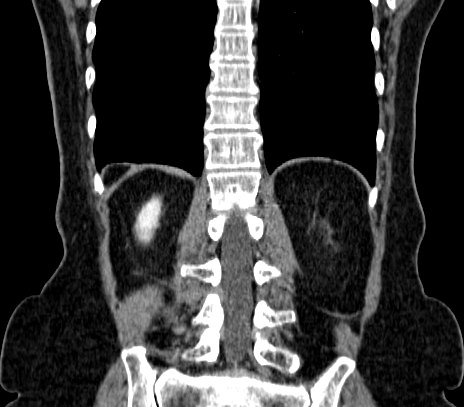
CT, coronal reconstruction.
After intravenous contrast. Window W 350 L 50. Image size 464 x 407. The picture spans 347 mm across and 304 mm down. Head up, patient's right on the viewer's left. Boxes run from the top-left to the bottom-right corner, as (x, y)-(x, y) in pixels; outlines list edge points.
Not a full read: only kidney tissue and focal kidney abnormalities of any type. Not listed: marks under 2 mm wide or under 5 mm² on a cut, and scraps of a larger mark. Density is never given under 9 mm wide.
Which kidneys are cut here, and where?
Right kidney tissue: (134, 194)-(164, 245). No left kidney on this image.
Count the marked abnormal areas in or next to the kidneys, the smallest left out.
None.
The right kidney shows no marked abnormality here.